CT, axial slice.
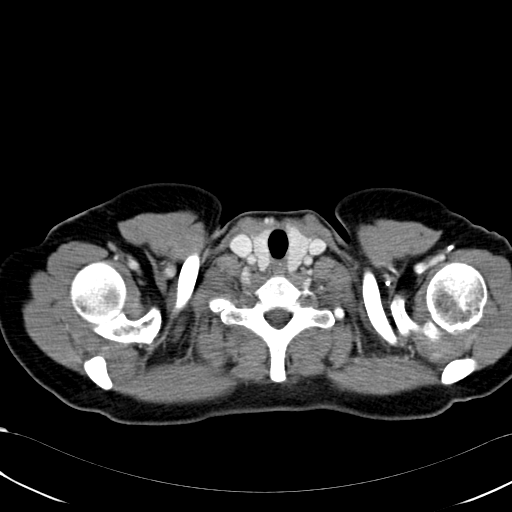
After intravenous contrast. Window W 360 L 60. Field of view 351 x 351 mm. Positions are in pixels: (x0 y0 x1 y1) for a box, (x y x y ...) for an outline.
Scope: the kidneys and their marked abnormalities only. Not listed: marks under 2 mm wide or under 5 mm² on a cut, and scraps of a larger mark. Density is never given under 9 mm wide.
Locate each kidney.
The slice lies above the level of the kidneys, by about 24 cm; no kidney tissue is cut.
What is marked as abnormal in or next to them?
None.